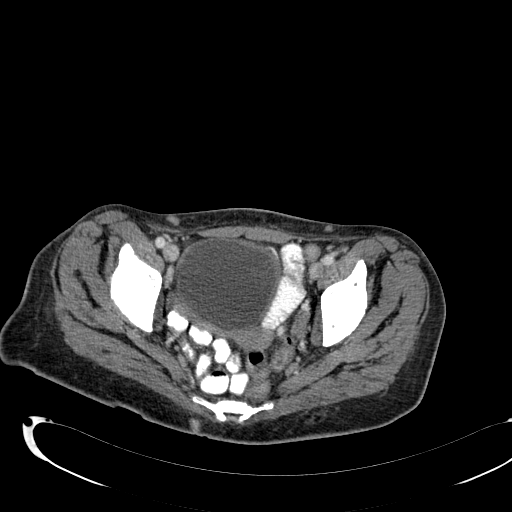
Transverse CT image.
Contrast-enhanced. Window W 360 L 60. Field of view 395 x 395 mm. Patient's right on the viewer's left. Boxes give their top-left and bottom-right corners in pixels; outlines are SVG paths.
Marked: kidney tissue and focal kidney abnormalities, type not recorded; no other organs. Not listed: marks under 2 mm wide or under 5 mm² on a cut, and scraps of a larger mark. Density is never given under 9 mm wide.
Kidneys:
The slice lies below the level of the kidneys, by roughly 11 cm; no kidney tissue is cut.